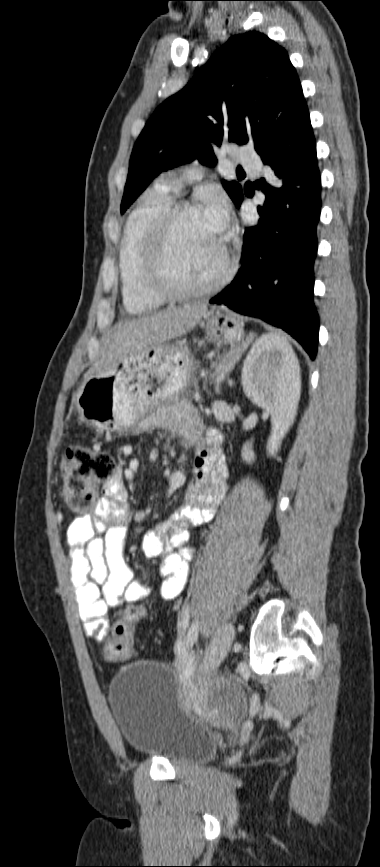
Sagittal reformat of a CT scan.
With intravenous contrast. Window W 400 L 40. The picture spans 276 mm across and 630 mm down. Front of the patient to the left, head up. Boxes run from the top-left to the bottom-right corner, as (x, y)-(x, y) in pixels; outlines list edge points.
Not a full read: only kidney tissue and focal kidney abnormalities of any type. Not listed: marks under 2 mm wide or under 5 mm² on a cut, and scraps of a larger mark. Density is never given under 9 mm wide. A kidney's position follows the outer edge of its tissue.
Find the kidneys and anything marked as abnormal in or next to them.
Left kidney tissue: in two parts, outline (267, 332) (281, 332) (287, 337) (295, 353) (296, 362) (300, 372) (300, 381) (302, 389) (297, 404) (297, 416) (292, 422) (292, 425) (286, 431) (283, 440) (278, 447) (277, 452) (268, 451) (269, 440) (272, 436) (271, 417) (266, 413) (265, 409) (254, 405) (249, 400) (246, 396) (242, 384) (242, 370) (245, 364) (247, 353) (255, 341) and outline (245, 444) (253, 444) (254, 445) (254, 453) (256, 455) (252, 466) (246, 465) (243, 460) (243, 449).
The left kidney shows no marked focal lesion here.